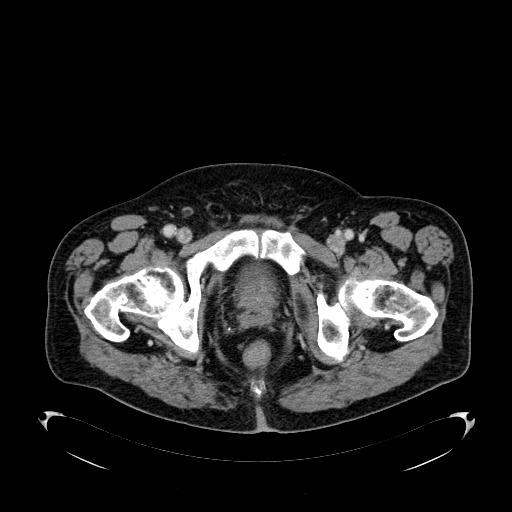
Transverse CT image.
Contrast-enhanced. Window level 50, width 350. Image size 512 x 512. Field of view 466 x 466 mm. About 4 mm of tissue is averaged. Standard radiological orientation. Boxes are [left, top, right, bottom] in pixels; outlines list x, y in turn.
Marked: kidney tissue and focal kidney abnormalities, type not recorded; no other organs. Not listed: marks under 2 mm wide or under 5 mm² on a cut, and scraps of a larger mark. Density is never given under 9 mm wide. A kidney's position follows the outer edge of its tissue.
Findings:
The slice lies below the level of the kidneys, by roughly 22 cm; no kidney tissue is cut.